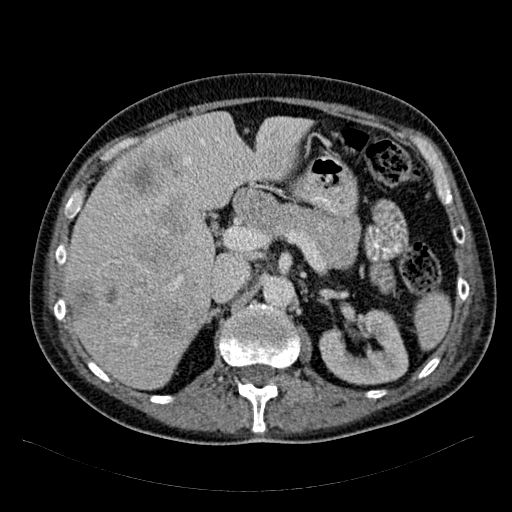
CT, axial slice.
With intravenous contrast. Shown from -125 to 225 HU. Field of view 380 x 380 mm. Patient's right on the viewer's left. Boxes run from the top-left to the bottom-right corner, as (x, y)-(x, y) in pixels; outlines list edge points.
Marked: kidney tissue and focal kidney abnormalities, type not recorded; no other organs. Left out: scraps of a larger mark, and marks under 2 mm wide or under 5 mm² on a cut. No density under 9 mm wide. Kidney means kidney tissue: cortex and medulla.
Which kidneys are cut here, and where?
The right kidney is not seen on this cut. The left renal parenchyma is at (318, 307)-(411, 387), cut through its mid portion.
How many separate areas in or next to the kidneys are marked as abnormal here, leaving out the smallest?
None.
No focal abnormality is marked in the left kidney on this image.